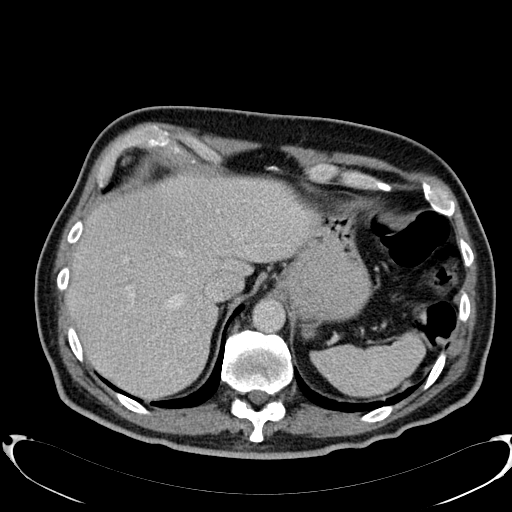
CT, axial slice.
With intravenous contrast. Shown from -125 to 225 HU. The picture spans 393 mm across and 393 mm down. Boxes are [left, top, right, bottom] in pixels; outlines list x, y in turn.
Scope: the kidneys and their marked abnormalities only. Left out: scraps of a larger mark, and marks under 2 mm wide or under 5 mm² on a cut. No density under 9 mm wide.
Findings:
No kidney is on this slice, which lies roughly 4 cm above the level of the kidneys.